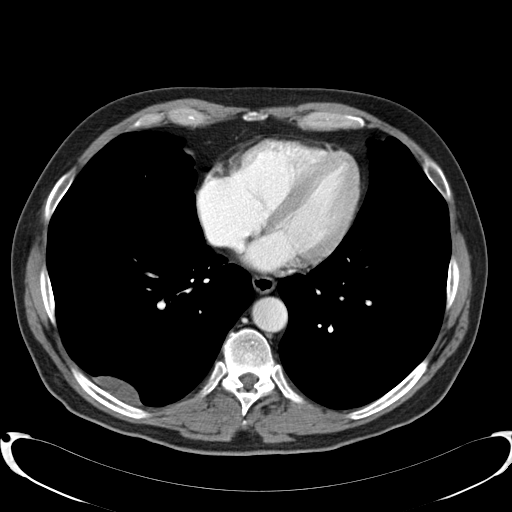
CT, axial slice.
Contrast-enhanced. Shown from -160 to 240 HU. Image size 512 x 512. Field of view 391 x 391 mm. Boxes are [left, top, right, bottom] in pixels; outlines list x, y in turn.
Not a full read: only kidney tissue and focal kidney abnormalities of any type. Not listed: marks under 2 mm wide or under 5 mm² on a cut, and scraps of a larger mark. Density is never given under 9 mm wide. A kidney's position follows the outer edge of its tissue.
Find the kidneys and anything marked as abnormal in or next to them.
The slice lies above the level of the kidney, by about 11 cm; no kidney tissue is cut.